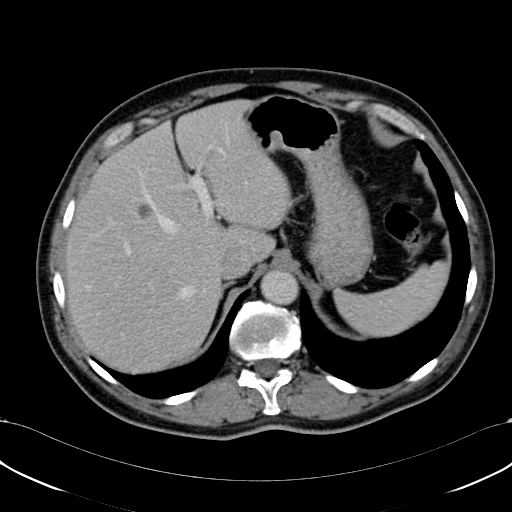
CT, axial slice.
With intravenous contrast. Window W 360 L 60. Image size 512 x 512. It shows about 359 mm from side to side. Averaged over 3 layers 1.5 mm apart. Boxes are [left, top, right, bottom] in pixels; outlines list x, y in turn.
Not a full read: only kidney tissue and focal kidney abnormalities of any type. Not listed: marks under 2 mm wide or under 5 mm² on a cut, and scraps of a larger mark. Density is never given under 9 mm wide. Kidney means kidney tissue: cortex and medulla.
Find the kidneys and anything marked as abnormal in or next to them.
The slice lies above the level of the kidneys, by roughly 3 cm; no kidney tissue is cut.